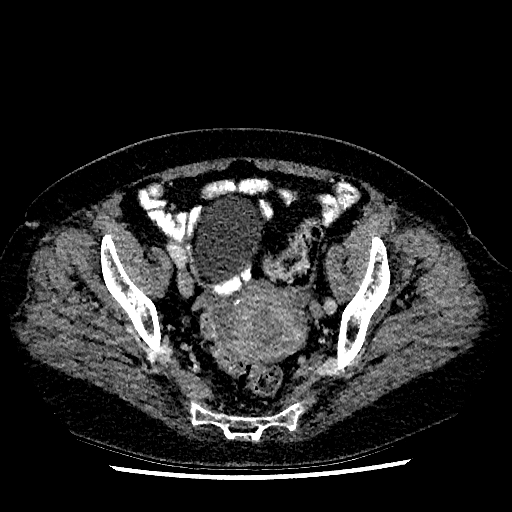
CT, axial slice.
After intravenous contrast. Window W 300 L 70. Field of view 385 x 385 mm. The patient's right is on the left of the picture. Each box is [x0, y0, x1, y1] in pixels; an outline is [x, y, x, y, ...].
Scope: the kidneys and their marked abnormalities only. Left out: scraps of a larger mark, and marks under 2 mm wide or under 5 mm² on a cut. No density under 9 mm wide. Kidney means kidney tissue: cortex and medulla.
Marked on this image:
This slice is roughly 12 cm below the level of the kidneys and shows no kidney.